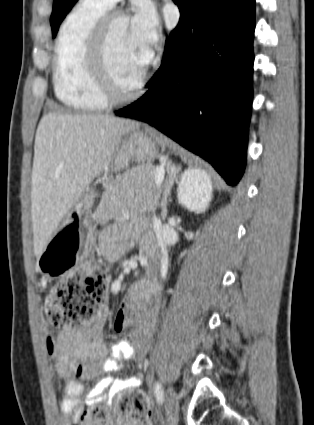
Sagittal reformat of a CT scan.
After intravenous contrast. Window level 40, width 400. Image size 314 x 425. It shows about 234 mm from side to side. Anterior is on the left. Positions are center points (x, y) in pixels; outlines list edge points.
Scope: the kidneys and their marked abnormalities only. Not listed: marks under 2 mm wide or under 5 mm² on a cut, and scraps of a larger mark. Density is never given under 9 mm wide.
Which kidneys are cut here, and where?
Left kidney tissue: outline (191, 167) (204, 171) (208, 180) (212, 182) (211, 195) (209, 197) (211, 198) (208, 204) (201, 210) (194, 210) (192, 208) (188, 208) (180, 203) (181, 201) (177, 196) (180, 194) (178, 191) (184, 179) (183, 177) (184, 172) (189, 171).
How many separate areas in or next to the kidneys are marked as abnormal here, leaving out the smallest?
None.
No focal abnormality is marked in the left kidney on this image.